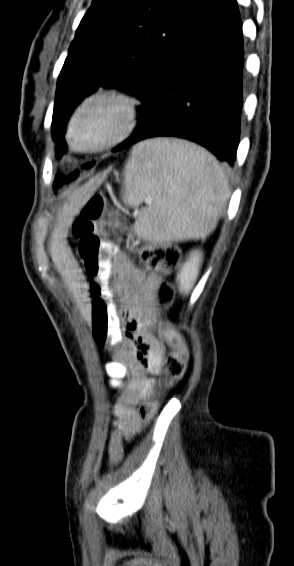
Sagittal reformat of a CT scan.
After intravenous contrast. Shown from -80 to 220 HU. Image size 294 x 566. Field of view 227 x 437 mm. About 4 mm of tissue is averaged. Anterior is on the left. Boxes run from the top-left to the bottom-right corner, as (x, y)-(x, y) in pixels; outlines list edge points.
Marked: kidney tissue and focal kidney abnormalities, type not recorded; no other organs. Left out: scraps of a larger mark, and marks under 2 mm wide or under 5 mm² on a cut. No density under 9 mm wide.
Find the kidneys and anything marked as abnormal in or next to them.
The left renal parenchyma is at (176, 251)-(204, 295).
No focal abnormality is marked in the left kidney on this image.